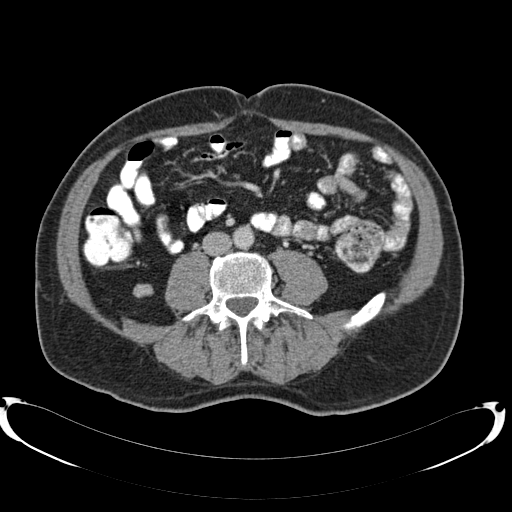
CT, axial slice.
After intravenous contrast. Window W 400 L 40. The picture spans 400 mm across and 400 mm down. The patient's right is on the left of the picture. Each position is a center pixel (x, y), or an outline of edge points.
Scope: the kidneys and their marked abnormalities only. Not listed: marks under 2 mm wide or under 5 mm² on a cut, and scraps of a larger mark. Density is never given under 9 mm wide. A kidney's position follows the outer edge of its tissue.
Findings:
No kidney is on this slice, which lies less than 3 cm below the level of the kidneys.